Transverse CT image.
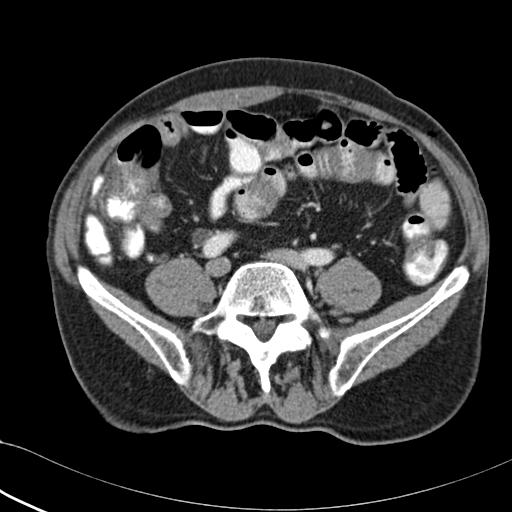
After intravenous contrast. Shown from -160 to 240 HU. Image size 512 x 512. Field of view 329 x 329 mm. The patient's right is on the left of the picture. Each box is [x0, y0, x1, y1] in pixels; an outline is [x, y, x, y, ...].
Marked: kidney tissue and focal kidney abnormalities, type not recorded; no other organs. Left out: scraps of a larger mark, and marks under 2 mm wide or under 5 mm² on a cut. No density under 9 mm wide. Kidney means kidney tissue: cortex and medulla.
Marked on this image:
The slice lies below the level of the kidney, by about 5 cm; no kidney tissue is cut.